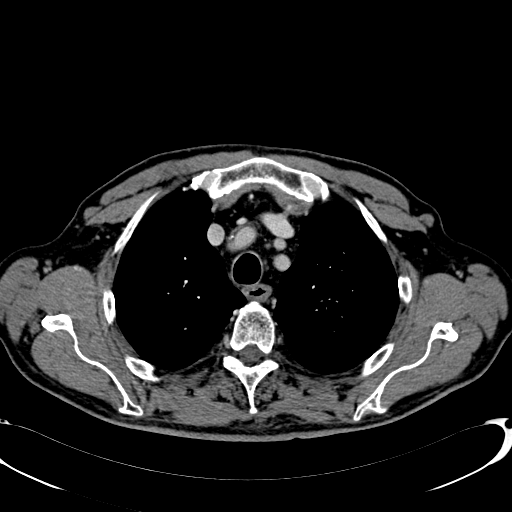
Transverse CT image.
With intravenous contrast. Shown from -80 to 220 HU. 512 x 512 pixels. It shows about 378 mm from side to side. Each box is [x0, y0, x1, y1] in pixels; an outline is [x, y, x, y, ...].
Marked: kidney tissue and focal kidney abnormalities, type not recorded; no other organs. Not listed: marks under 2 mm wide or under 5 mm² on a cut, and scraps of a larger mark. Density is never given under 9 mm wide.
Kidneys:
No kidney is on this slice, which lies roughly 26 cm above the level of the kidneys.